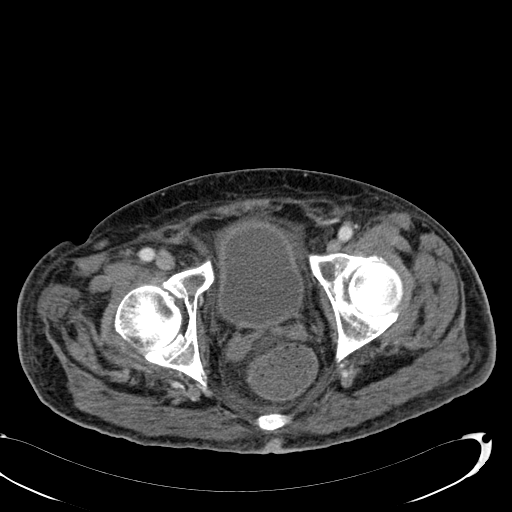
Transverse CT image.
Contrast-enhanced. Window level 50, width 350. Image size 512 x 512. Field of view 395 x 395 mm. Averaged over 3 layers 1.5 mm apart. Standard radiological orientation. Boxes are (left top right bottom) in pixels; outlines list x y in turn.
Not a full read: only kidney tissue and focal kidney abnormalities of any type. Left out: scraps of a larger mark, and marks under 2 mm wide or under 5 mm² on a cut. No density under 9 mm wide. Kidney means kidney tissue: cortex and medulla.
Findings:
This slice is roughly 12 cm below the level of the kidneys and shows no kidney.